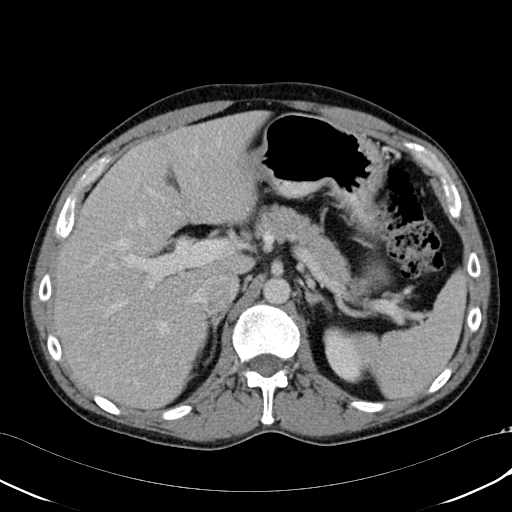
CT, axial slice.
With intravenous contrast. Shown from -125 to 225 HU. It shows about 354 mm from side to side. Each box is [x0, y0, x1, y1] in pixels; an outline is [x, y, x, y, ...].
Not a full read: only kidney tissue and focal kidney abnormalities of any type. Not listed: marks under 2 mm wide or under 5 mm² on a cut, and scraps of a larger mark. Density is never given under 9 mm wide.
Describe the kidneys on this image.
The right kidney is not seen on this cut. Left kidney [323, 327, 365, 384], cut through its upper third.
No lesion is recorded in the left kidney on this cut.